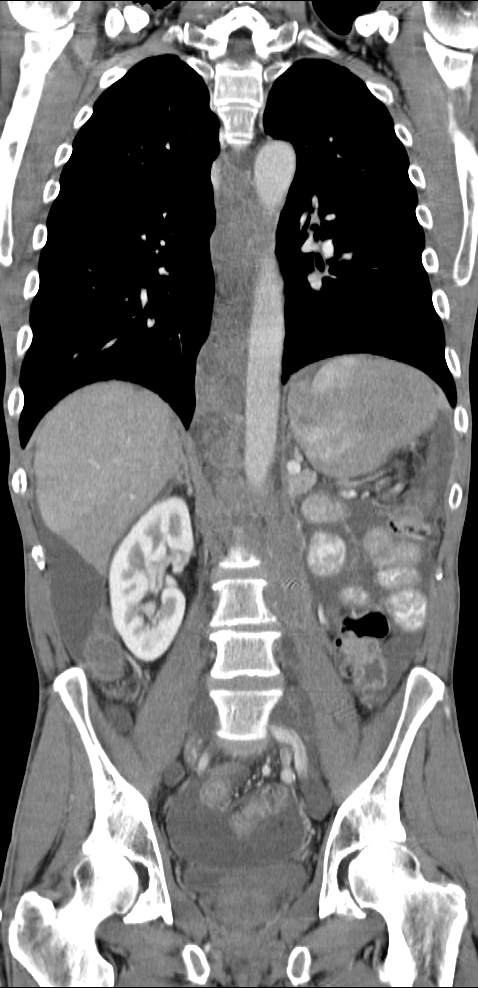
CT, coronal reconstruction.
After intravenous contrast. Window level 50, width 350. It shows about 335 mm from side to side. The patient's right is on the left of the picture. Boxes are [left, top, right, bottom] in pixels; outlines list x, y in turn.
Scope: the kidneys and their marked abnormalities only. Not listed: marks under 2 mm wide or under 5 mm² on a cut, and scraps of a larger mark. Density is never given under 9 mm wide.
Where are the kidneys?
Right kidney [108, 496, 194, 664]. No left kidney on this image.
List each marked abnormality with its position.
No focal abnormality is marked in the right kidney on this image.